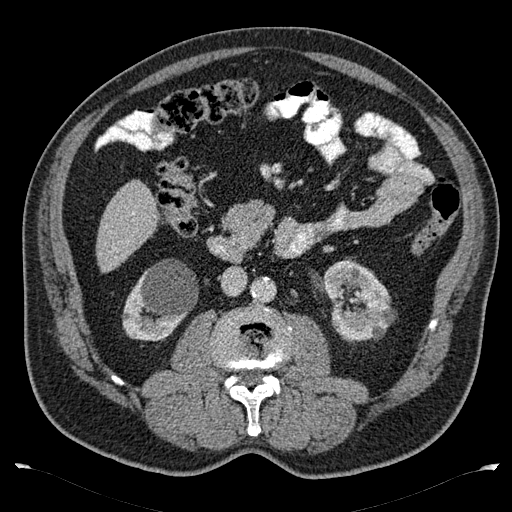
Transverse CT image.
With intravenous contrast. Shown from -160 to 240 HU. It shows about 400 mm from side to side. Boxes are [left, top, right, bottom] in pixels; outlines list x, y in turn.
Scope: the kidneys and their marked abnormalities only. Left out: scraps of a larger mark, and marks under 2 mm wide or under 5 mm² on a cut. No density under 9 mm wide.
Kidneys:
Right kidney tissue: outline [146, 272, 147, 273, 141, 287, 141, 298, 146, 308, 141, 311, 141, 317, 144, 320, 156, 321, 158, 319, 157, 313, 162, 315, 172, 315, 187, 312, 178, 322, 171, 333, 165, 339, 154, 343, 142, 341, 130, 336, 125, 331, 124, 328, 124, 320, 128, 320, 131, 315, 129, 313, 124, 312, 127, 298, 139, 278]; the slice crosses its lower third. Left kidney tissue: outline [341, 261, 356, 263, 369, 270, 379, 280, 390, 298, 387, 301, 387, 304, 390, 305, 390, 308, 385, 309, 380, 316, 381, 320, 389, 326, 387, 329, 380, 325, 375, 326, 372, 329, 372, 338, 366, 341, 351, 342, 340, 337, 337, 329, 341, 327, 338, 324, 336, 326, 335, 325, 332, 318, 332, 298, 326, 291, 324, 285, 324, 274, 330, 267, 336, 264, 337, 262].
| Finding and side | Description | Size on this cut | Attenuation | Position |
|---|---|---|---|---|
| abnormality, right kidney | lateral part | 7 mm | - | [121, 311, 132, 321] |
| abnormality, right kidney | anteromedial part | 46 mm | average density 10 HU, close to water in density | outline [166, 258, 176, 258, 185, 263, 193, 271, 199, 286, 199, 297, 196, 305, 191, 310, 182, 314, 161, 315, 147, 309, 141, 299, 141, 286, 147, 272, 157, 262] |
| abnormality, left kidney | smaller than 5 mm in this plane | - | - | [334, 323, 342, 330] |
| abnormality, left kidney | anterior part | 8 mm | - | [350, 267, 361, 279] |
| abnormality, left kidney | - | 13 mm | about 15 HU inside, lower than the kidney tissue beside it (about 95 HU) | [371, 324, 388, 342] |
| abnormality, left kidney | seen only at its margin on this cut | - | - | [379, 307, 397, 327] |
| abnormality, left kidney | lateral part | 6 mm | - | [386, 297, 393, 306] |